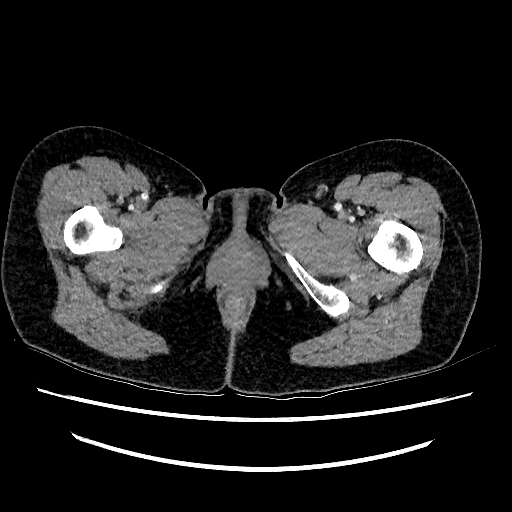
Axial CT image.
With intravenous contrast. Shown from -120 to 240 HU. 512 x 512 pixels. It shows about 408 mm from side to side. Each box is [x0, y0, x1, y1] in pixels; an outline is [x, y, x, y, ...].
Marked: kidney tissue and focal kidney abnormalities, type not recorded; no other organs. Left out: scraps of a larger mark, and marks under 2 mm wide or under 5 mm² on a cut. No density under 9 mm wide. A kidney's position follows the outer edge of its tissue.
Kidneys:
The slice lies below the level of the kidneys, by about 25 cm; no kidney tissue is cut.